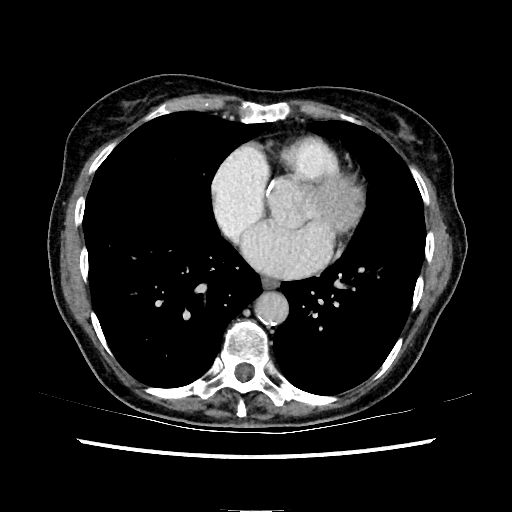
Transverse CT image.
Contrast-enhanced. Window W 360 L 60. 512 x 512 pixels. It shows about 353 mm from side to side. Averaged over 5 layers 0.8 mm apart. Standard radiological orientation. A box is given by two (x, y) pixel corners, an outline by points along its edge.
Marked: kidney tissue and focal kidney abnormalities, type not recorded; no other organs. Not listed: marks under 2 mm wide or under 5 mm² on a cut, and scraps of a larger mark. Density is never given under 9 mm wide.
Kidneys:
No kidney is on this slice, which lies about 9 cm above the level of the kidneys.